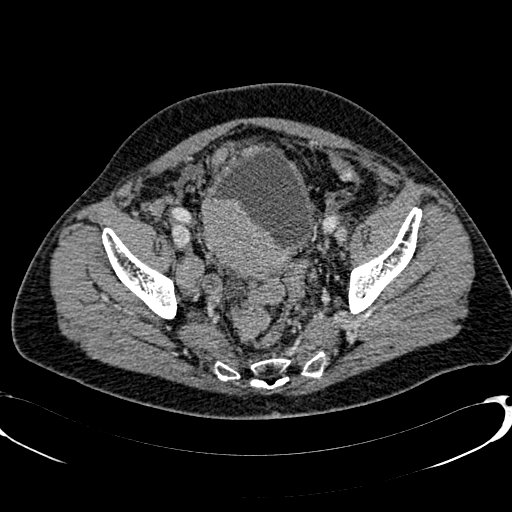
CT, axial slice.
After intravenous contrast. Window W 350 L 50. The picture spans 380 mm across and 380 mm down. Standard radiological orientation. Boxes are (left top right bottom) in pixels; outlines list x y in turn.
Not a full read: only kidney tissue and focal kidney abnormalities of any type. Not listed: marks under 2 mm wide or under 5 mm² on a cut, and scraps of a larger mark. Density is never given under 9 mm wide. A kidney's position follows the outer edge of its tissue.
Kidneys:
No kidney is on this slice, which lies roughly 12 cm below the level of the kidneys.